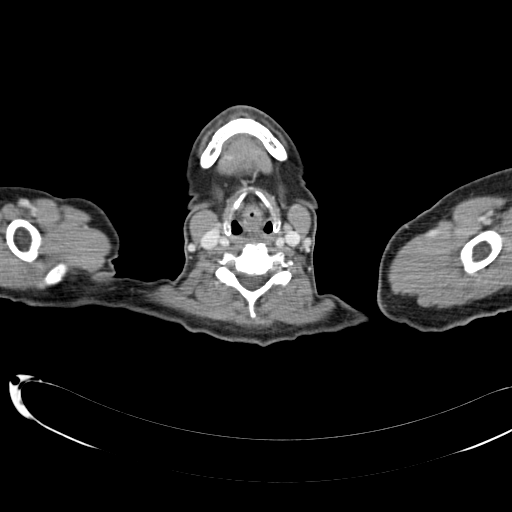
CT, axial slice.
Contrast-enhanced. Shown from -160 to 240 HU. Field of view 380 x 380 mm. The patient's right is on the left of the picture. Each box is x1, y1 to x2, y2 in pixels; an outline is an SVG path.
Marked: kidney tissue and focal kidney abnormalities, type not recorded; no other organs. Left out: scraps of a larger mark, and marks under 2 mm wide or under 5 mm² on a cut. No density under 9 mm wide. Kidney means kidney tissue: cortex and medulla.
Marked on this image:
No kidney is on this slice, which lies about 29 cm above the level of the kidneys.